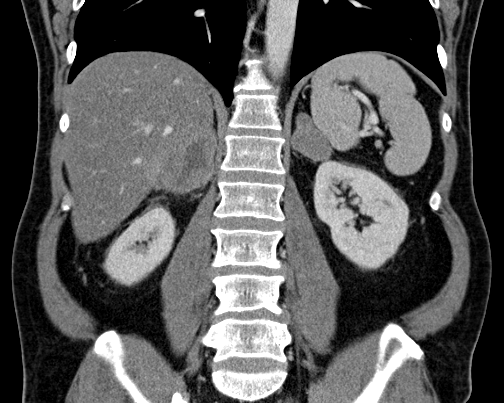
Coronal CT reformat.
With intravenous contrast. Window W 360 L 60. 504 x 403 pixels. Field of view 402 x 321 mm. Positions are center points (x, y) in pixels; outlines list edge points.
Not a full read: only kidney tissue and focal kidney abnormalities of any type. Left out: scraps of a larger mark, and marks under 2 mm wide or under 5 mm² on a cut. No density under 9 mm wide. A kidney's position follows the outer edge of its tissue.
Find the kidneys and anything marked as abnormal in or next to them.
Right kidney tissue: outline (153, 208) (164, 208) (168, 211) (173, 219) (174, 238) (172, 246) (167, 256) (145, 278) (133, 285) (123, 284) (114, 279) (106, 269) (106, 260) (108, 258) (111, 246) (138, 217) (142, 216) (143, 214). Left kidney tissue: outline (326, 161) (335, 161) (351, 167) (365, 168) (369, 170) (388, 183) (406, 204) (409, 210) (409, 215) (405, 239) (395, 254) (382, 267) (377, 269) (365, 269) (351, 261) (336, 246) (332, 240) (330, 229) (319, 217) (314, 205) (315, 181) (316, 174) (319, 168).
No focal abnormality is marked in either kidney on this image.